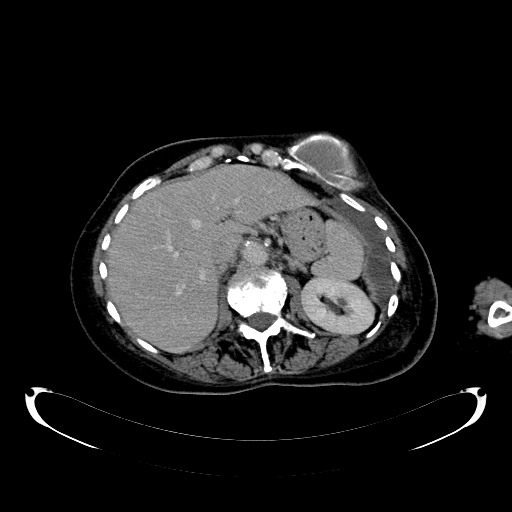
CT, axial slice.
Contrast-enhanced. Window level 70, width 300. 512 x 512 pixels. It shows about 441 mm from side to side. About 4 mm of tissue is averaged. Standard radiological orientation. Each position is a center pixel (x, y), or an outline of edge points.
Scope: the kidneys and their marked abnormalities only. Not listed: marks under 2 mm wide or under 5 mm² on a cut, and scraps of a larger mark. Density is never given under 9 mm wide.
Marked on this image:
No right kidney on this image. Left kidney tissue: outline (323, 277) (345, 279) (354, 284) (365, 293) (376, 308) (374, 321) (370, 327) (364, 332) (357, 335) (341, 335) (322, 329) (314, 324) (308, 318) (304, 312) (302, 305) (301, 291) (310, 280), cut through its upper third.
1.0 x 0.8 cm lesion of the left kidney, at center (342, 302).